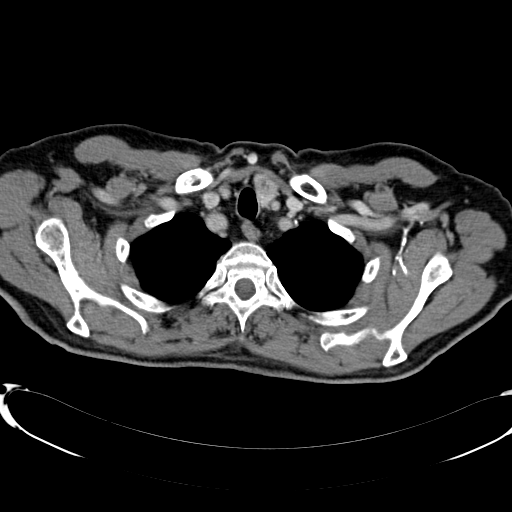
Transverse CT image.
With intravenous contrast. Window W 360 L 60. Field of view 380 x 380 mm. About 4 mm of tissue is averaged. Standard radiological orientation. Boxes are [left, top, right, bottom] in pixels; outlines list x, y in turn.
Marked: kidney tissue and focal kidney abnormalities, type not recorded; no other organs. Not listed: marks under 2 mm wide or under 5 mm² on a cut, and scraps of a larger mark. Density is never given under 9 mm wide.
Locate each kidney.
The slice lies above the level of the kidney, by about 29 cm; no kidney tissue is cut.
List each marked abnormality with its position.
None.